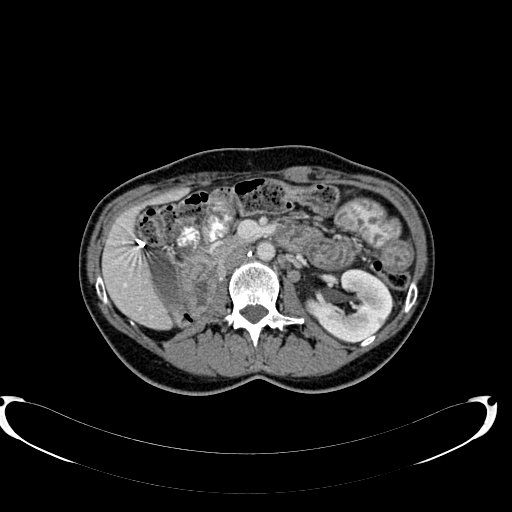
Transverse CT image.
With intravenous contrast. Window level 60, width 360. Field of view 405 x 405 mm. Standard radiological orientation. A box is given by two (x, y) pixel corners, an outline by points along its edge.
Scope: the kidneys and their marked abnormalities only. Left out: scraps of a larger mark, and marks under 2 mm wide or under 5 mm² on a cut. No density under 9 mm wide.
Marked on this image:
There is no right kidney. Left kidney tissue: (305, 268)-(394, 344); the slice crosses its interpolar region.
6 x 4 mm focal abnormality of the left kidney, posterolateral part, at (377, 317)-(385, 325).